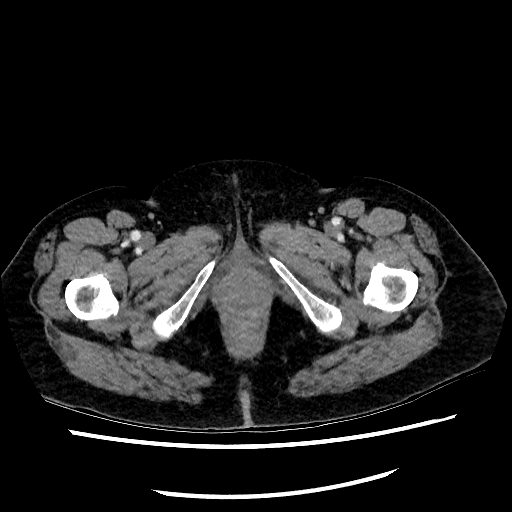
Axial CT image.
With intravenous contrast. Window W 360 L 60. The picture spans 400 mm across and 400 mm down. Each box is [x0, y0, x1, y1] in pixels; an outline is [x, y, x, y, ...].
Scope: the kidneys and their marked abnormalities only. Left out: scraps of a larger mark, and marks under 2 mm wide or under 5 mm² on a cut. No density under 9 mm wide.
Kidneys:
The slice lies below the level of the kidneys, by about 19 cm; no kidney tissue is cut.